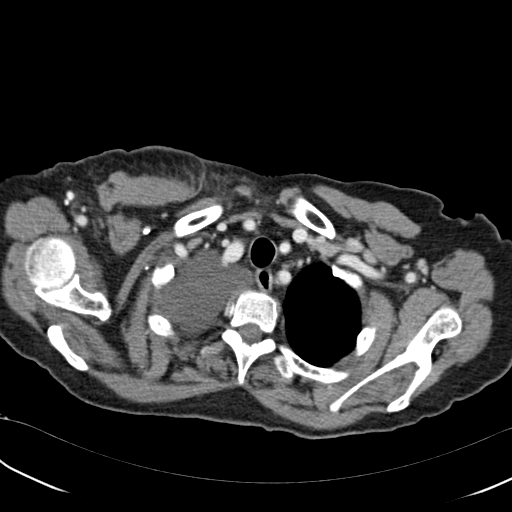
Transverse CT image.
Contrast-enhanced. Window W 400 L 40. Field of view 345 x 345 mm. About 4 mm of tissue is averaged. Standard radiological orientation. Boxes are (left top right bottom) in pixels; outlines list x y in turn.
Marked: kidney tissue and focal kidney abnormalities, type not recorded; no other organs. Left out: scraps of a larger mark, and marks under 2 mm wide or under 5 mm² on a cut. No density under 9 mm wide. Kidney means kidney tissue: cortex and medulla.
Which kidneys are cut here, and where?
No kidney is on this slice, which lies about 23 cm above the level of the kidney.
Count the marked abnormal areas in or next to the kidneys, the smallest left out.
None.